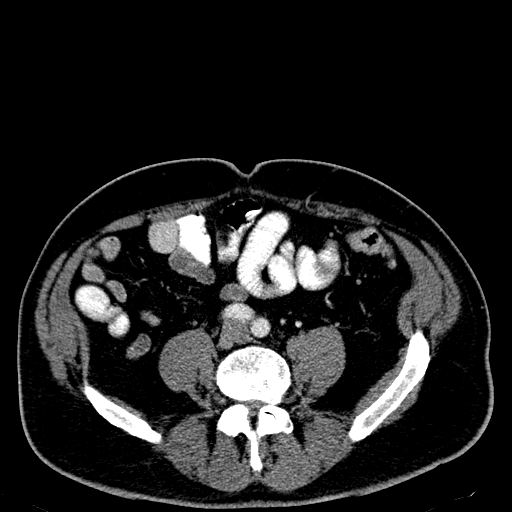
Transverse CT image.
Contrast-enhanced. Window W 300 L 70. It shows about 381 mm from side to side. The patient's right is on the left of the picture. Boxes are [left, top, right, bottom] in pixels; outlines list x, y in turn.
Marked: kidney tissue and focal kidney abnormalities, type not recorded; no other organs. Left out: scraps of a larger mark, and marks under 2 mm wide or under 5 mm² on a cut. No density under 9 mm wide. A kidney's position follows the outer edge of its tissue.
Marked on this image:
The slice lies below the level of the kidneys, by about 6 cm; no kidney tissue is cut.